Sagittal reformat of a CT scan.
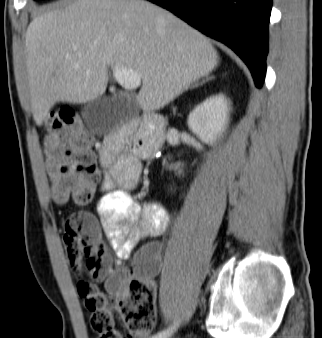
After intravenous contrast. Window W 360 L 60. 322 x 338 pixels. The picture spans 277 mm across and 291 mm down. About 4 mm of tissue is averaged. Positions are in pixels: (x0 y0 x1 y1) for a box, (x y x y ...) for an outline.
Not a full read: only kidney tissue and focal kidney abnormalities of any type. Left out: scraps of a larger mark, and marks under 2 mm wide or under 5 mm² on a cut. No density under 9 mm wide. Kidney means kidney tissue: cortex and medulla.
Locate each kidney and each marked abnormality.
Right kidney (187 92 231 145).